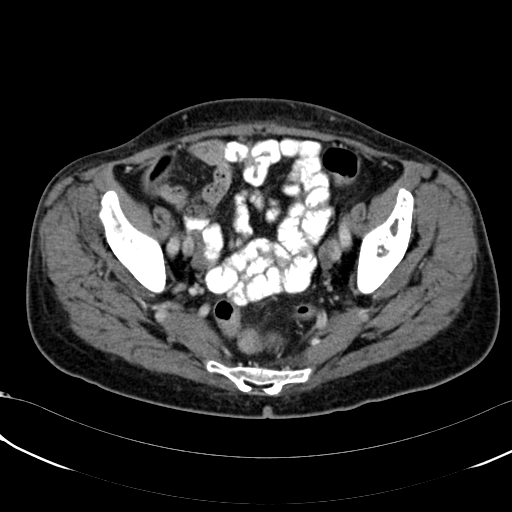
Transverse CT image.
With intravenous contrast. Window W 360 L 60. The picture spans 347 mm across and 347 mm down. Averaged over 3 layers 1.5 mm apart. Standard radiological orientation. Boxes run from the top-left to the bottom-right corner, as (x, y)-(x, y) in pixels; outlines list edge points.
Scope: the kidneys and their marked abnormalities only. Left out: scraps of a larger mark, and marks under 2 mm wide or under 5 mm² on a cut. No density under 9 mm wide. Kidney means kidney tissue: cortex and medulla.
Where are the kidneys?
This slice is roughly 10 cm below the level of the kidneys and shows no kidney.
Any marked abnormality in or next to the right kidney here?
No.
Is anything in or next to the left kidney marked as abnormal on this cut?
No.